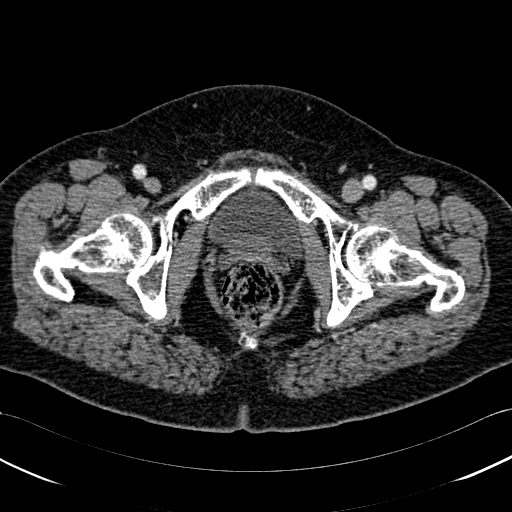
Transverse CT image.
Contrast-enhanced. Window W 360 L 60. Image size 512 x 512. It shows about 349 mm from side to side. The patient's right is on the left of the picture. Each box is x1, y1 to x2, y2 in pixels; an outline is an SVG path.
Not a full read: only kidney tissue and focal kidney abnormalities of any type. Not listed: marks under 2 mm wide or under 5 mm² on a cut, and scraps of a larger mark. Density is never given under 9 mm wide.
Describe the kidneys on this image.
This slice is about 17 cm below the level of the kidneys and shows no kidney.